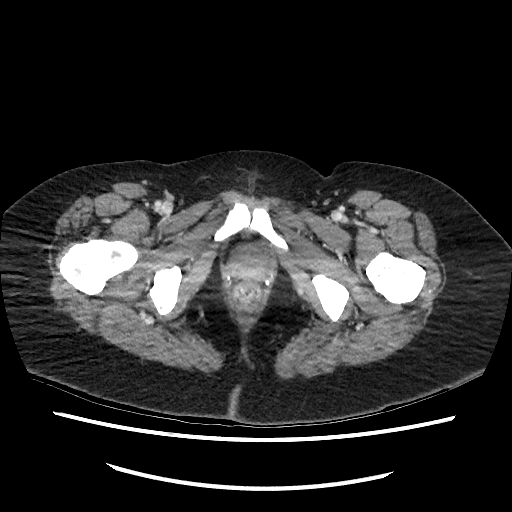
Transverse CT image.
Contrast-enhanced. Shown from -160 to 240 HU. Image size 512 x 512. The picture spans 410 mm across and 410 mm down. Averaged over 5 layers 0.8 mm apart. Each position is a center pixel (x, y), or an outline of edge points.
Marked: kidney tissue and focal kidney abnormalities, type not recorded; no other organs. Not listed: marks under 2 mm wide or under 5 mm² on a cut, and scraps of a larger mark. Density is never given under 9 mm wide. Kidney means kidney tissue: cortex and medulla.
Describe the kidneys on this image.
This slice is roughly 16 cm below the level of the kidneys and shows no kidney.